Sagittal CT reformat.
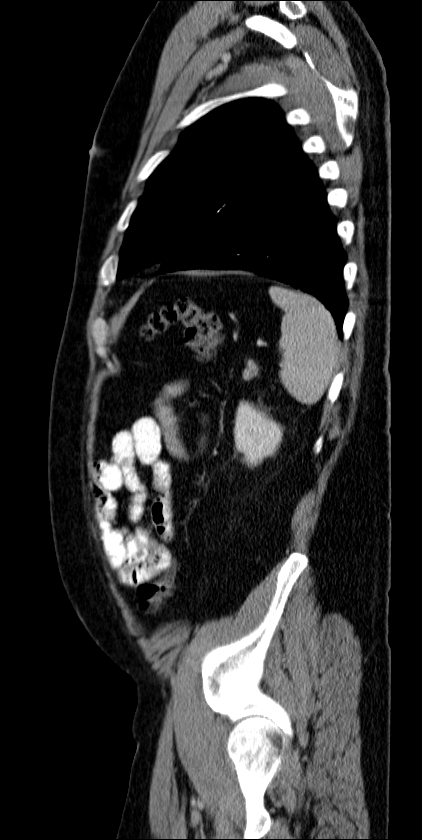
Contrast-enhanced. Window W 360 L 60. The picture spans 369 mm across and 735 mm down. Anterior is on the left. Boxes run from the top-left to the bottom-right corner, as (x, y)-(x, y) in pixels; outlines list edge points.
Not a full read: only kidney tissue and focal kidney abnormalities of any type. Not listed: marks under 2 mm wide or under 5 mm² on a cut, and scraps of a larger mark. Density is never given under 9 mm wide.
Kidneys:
Left kidney (233, 401)-(285, 467).